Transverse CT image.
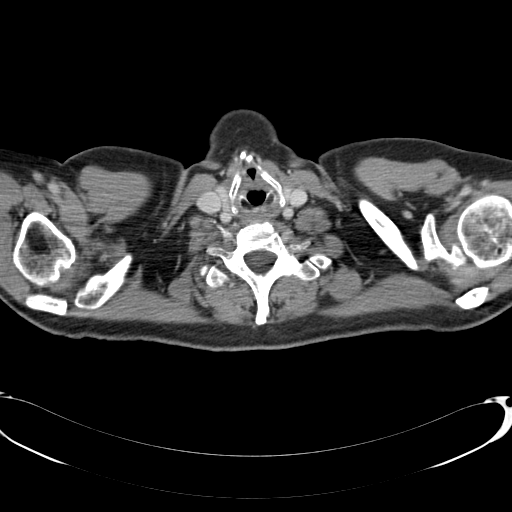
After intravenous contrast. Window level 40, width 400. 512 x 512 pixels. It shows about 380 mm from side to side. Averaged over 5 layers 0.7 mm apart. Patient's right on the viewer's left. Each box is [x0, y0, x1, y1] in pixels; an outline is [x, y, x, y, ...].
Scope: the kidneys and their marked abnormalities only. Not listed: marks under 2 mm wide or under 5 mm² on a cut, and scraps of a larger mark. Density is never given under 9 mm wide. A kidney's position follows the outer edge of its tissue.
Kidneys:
No kidney is on this slice, which lies about 26 cm above the level of the kidneys.